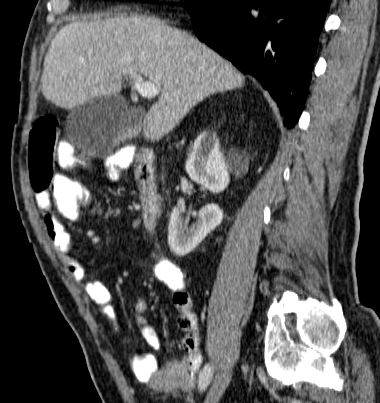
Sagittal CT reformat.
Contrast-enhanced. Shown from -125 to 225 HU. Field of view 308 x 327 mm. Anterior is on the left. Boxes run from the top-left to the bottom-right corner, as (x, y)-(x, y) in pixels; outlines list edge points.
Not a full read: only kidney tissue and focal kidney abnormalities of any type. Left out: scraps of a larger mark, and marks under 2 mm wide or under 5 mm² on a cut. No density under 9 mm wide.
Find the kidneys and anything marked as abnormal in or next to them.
Right kidney tissue: in two parts, outline (208, 204) (216, 204) (222, 209) (225, 216) (223, 220) (198, 246) (185, 255) (176, 255) (171, 250) (168, 242) (168, 231) (170, 227) (172, 210) (180, 209) (187, 220) (193, 222) (197, 215) (198, 209) and outline (211, 130) (219, 132) (220, 141) (223, 148) (223, 154) (227, 165) (228, 181) (226, 188) (221, 191) (208, 191) (204, 189) (201, 185) (198, 185) (189, 176) (185, 168) (186, 161) (191, 151) (192, 144) (198, 135) (203, 131) (207, 131) (207, 135) (202, 140) (201, 154) (206, 155) (214, 147) (216, 144) (212, 140) (213, 136).
The right kidney has an abnormality of 20 x 11 mm, upper pole, at (200, 130)-(217, 156); average density 25 HU, lower than the kidney tissue beside it (about 95 HU). The right kidney has an abnormality of 26 x 18 mm, posterior upper pole, at (224, 147)-(251, 179); average density 15 HU, near water density, darker than the nearby kidney tissue (about 135 HU).